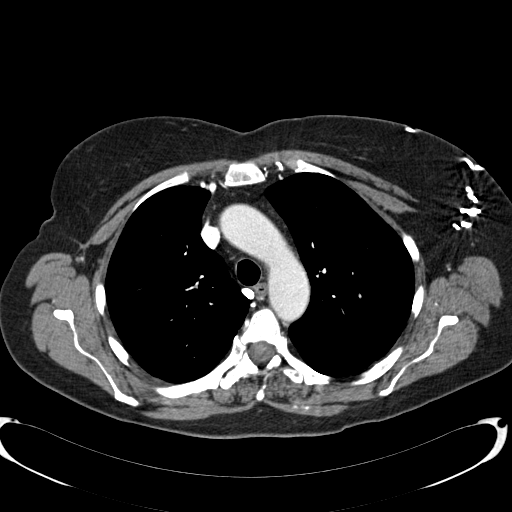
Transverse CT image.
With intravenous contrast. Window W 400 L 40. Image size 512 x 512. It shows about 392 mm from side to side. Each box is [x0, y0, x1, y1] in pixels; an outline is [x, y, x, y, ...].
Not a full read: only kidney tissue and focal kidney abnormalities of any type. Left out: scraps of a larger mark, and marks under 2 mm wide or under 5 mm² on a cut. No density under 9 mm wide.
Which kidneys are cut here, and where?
The slice lies above the level of the kidneys, by roughly 21 cm; no kidney tissue is cut.
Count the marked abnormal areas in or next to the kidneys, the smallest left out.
None.